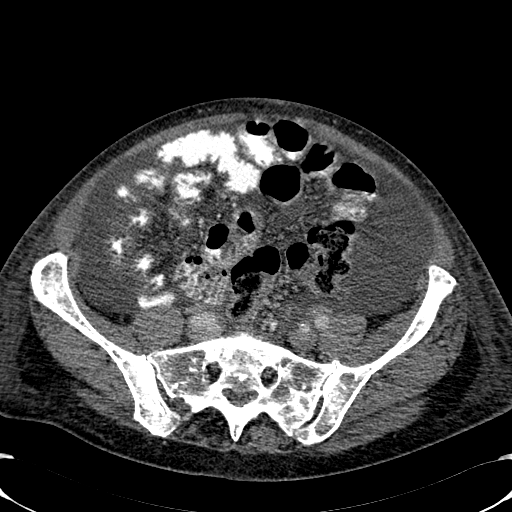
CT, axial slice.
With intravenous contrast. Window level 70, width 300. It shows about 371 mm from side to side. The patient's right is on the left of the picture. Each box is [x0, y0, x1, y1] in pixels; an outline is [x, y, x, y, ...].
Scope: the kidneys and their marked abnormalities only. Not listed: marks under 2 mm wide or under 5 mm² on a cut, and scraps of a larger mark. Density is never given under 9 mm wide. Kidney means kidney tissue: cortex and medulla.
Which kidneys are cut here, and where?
This slice is about 6 cm below the level of the kidneys and shows no kidney.
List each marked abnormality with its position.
None.